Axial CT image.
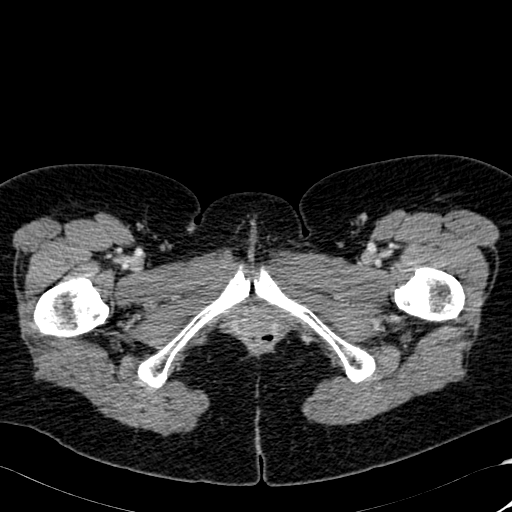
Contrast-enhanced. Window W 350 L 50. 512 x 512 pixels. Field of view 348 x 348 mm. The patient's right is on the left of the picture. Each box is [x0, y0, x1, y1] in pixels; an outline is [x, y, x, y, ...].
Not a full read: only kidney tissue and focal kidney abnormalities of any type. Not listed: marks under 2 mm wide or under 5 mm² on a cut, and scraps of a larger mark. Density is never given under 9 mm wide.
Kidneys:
No kidney is on this slice, which lies about 19 cm below the level of the kidneys.